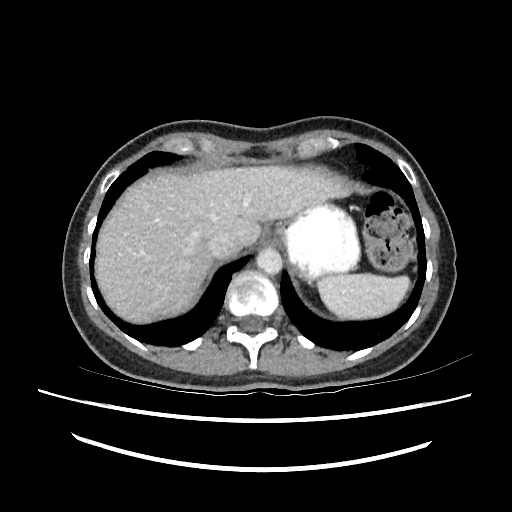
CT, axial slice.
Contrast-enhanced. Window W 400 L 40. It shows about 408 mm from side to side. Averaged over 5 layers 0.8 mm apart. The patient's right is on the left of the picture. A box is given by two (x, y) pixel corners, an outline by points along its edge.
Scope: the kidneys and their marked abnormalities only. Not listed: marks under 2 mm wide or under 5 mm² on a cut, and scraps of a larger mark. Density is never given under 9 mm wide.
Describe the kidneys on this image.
No kidney is on this slice, which lies less than 3 cm above the level of the kidneys.